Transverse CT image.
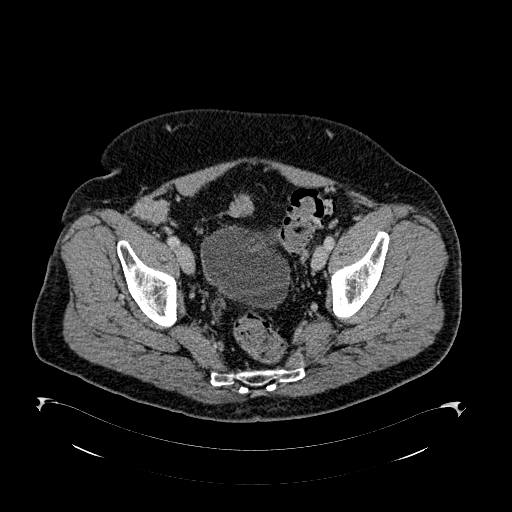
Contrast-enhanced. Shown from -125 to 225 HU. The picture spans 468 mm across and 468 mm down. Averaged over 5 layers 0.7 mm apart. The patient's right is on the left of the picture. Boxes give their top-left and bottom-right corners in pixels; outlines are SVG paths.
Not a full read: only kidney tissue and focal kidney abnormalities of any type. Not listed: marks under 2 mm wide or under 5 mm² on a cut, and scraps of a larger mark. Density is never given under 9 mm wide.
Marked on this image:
This slice is about 17 cm below the level of the kidneys and shows no kidney.